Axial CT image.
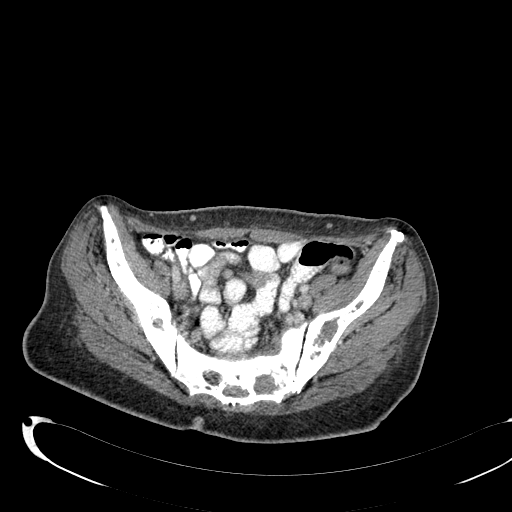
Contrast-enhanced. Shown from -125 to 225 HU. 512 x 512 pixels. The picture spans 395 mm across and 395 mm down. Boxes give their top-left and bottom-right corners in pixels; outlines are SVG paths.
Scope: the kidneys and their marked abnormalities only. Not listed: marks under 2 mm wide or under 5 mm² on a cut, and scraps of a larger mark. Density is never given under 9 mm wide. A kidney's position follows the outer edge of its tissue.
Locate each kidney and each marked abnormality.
This slice is roughly 7 cm below the level of the kidneys and shows no kidney.